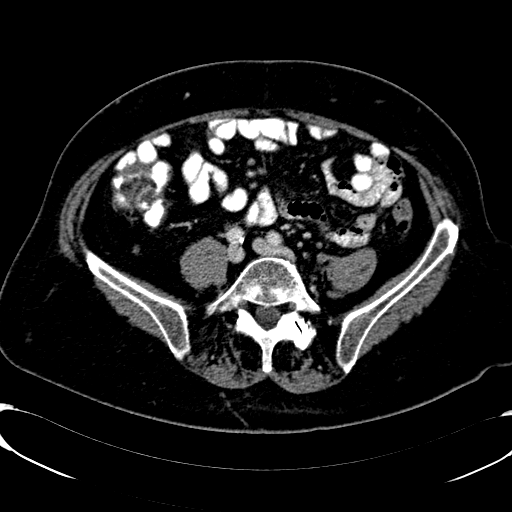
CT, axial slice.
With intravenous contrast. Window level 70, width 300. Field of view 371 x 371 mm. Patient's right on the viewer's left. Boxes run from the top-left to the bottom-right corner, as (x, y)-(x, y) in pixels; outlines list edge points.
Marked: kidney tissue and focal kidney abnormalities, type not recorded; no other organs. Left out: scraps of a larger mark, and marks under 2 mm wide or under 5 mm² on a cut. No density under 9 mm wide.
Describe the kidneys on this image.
The slice lies below the level of the kidneys, by roughly 4 cm; no kidney tissue is cut.